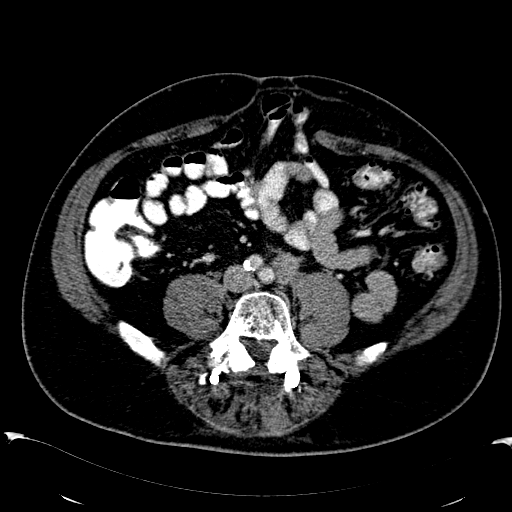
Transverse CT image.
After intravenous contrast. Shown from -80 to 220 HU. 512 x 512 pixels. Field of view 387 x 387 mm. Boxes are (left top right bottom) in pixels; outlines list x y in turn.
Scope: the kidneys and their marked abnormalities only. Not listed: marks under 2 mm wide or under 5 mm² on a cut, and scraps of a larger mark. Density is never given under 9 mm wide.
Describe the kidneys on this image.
This slice is about 4 cm below the level of the kidneys and shows no kidney.